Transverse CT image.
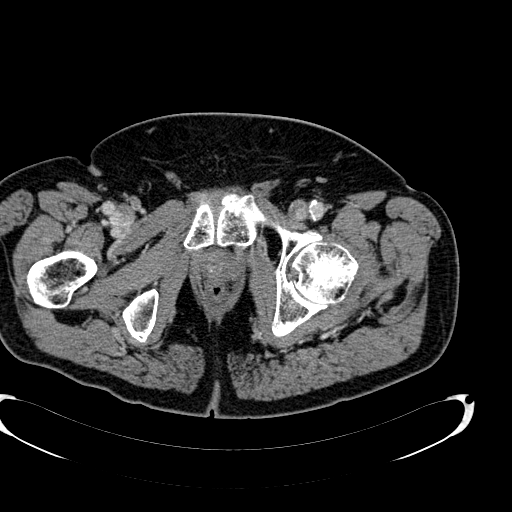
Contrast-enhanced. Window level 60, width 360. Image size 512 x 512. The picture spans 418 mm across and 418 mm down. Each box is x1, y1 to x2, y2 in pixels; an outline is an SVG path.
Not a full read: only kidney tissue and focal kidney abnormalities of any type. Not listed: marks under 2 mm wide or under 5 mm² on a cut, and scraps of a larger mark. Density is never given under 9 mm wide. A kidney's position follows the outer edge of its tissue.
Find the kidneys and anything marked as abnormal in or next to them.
No kidney is on this slice, which lies about 17 cm below the level of the kidneys.